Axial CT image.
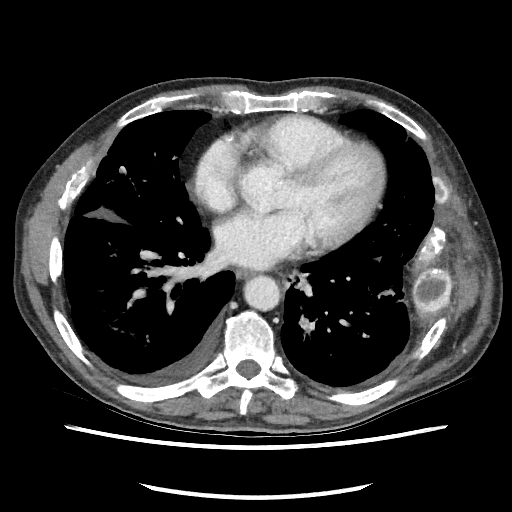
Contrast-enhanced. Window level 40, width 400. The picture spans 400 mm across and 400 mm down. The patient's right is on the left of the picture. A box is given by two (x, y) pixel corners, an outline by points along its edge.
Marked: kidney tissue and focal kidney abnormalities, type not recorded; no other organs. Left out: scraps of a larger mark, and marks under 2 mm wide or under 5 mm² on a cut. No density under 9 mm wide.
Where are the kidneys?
The slice lies above the level of the kidneys, by roughly 8 cm; no kidney tissue is cut.
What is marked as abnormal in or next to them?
None.